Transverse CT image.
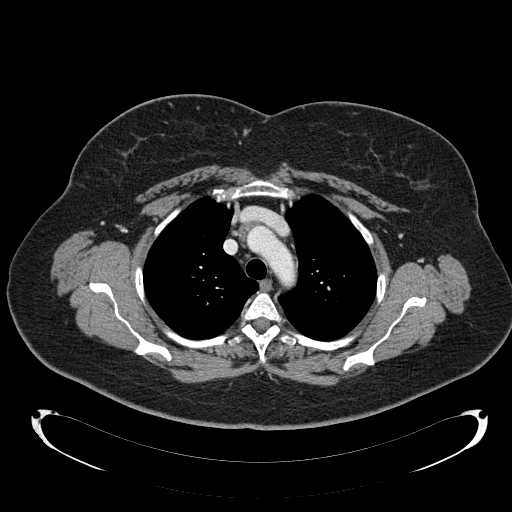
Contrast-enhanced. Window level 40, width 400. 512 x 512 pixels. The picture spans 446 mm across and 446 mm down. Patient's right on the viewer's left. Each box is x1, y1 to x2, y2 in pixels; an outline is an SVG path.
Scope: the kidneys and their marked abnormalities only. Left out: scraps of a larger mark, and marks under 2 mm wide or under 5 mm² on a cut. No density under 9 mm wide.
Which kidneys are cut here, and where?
No kidney is on this slice, which lies roughly 21 cm above the level of the kidneys.
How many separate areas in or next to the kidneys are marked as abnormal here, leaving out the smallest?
None.